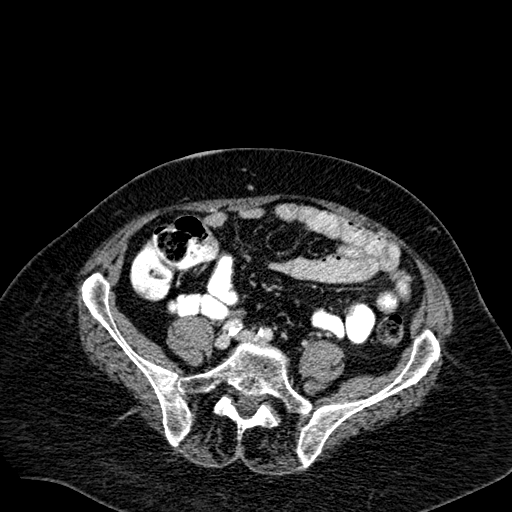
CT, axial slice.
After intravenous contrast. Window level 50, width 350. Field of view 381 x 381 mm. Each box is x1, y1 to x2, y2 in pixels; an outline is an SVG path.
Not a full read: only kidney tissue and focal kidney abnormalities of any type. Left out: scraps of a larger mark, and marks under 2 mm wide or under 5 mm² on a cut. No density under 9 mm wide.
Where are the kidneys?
No kidney is on this slice, which lies about 5 cm below the level of the kidneys.
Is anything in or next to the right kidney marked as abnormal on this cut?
No.
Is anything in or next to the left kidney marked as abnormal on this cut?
No.